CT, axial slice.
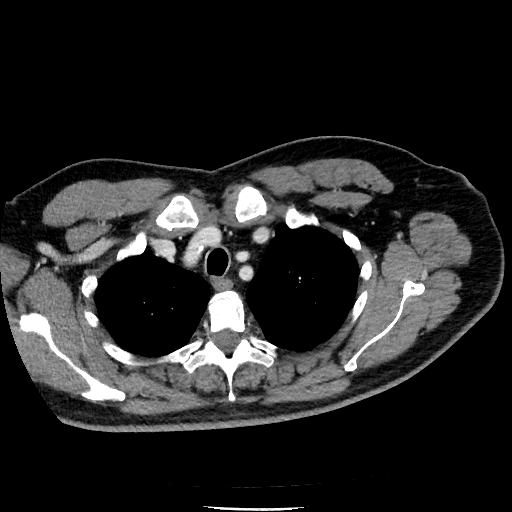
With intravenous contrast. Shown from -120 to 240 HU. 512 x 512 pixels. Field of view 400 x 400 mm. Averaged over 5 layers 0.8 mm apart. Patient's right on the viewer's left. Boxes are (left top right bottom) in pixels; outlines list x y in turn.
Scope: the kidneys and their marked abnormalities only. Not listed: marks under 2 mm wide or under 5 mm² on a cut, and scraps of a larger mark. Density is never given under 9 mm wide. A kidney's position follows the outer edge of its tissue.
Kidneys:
This slice is roughly 20 cm above the level of the kidney and shows no kidney.